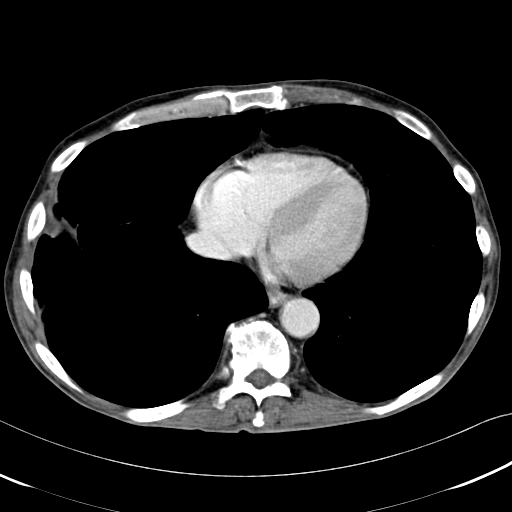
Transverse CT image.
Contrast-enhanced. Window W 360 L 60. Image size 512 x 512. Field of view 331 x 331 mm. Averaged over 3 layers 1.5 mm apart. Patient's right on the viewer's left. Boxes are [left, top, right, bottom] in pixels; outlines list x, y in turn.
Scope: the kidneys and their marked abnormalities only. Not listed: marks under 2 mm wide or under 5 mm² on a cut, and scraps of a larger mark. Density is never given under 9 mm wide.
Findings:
This slice is about 5 cm above the level of the kidneys and shows no kidney.